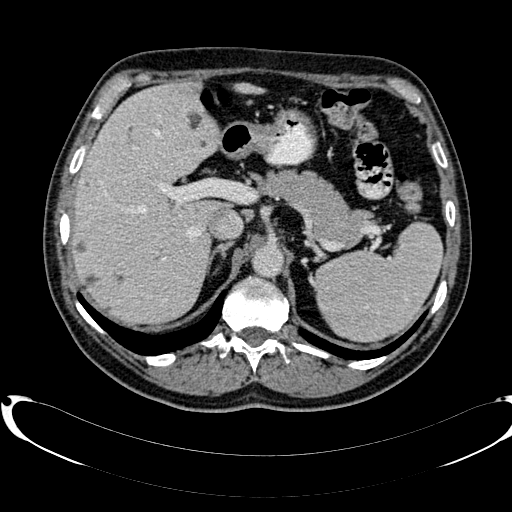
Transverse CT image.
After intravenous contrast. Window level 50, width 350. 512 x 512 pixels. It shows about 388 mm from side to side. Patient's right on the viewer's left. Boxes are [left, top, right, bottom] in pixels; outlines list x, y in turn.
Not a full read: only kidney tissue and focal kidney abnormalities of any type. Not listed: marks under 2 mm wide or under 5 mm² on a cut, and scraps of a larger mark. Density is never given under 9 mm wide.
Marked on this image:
No kidney is on this slice, which lies less than 3 cm above the level of the kidneys.